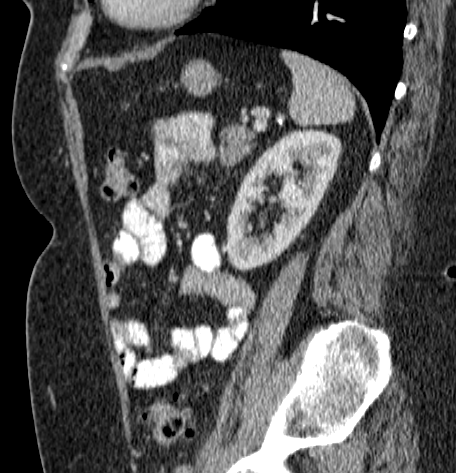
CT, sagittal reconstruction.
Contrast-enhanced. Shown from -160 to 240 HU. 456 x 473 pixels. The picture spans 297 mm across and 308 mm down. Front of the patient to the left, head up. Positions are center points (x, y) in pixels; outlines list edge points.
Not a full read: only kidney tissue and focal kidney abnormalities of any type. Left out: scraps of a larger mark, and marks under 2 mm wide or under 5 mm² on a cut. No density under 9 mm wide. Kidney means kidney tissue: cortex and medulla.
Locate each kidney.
Left kidney tissue: outline (303, 129) (321, 129) (327, 134) (333, 134) (339, 139) (341, 144) (341, 152) (339, 154) (338, 165) (336, 168) (335, 175) (328, 184) (316, 211) (298, 237) (281, 254) (269, 263) (266, 263) (259, 268) (254, 268) (250, 272) (239, 272) (233, 267) (228, 258) (227, 224) (228, 215) (232, 211) (233, 204) (241, 187) (242, 181) (248, 174) (248, 171) (252, 169) (256, 162) (261, 158) (265, 152) (270, 148) (274, 147) (282, 139) (286, 138) (289, 132) (301, 131).
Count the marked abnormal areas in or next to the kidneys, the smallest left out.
None.
No focal abnormality is marked in the left kidney on this image.